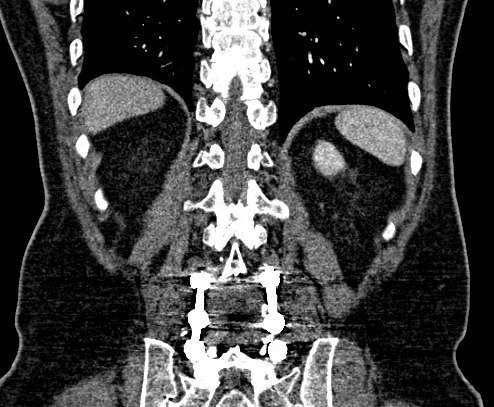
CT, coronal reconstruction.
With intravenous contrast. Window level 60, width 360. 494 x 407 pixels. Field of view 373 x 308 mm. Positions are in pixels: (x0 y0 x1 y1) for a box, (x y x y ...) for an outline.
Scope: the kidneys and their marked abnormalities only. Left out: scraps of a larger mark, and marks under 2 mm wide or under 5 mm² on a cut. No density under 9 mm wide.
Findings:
No right kidney on this image. The left renal parenchyma is at (312 140 347 176).
The left kidney shows no marked focal abnormality here.